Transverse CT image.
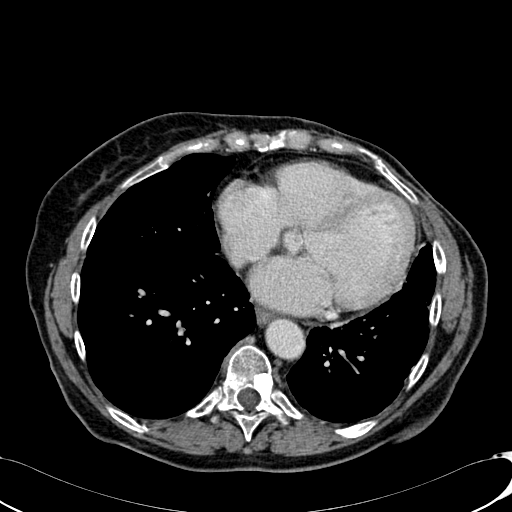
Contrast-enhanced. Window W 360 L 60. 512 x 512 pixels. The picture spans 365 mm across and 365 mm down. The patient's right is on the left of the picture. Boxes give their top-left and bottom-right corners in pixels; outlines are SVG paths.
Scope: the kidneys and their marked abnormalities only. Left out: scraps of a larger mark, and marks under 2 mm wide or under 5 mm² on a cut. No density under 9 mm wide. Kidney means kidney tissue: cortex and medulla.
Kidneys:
No kidney is on this slice, which lies about 6 cm above the level of the kidneys.